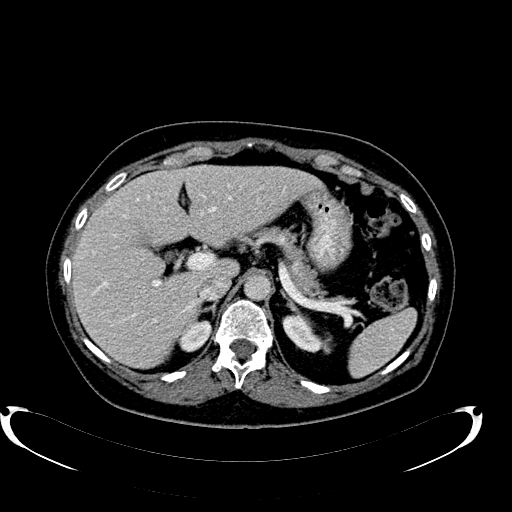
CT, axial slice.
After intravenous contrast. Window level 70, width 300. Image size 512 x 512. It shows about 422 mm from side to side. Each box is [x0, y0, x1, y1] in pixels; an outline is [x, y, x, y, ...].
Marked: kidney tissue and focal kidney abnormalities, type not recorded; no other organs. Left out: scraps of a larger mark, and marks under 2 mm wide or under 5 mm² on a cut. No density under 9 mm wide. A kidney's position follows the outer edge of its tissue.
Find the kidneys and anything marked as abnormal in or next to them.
Right kidney tissue: outline [201, 322, 207, 322, 210, 324, 209, 339, 205, 342, 203, 346, 196, 349, 195, 351, 184, 351, 181, 347, 180, 341, 182, 335, 190, 326]; the slice crosses its upper pole. Left kidney tissue: outline [290, 315, 302, 315, 304, 318, 306, 318, 311, 323, 314, 333, 319, 337, 323, 343, 323, 346, 318, 351, 309, 352, 306, 351, 305, 349, 298, 347, 286, 334, 283, 325, 283, 320, 284, 318, 289, 317]; the slice crosses its upper pole.
No abnormality is recorded in either kidney on this cut.